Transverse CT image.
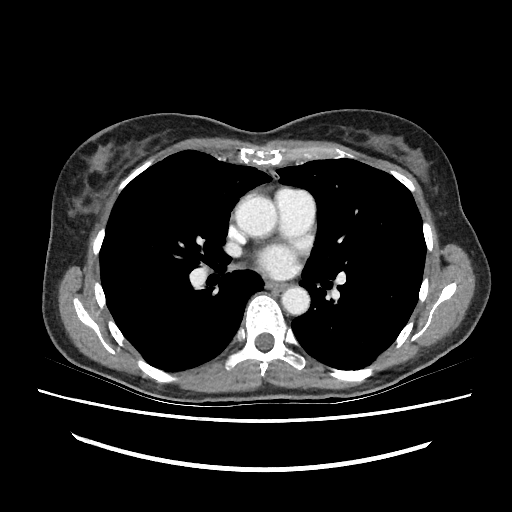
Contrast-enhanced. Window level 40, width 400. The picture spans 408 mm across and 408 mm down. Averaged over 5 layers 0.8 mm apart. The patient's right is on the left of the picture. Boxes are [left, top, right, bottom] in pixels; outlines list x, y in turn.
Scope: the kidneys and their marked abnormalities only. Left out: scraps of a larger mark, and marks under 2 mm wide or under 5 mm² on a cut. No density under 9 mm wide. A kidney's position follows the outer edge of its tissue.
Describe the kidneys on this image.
This slice is about 13 cm above the level of the kidneys and shows no kidney.